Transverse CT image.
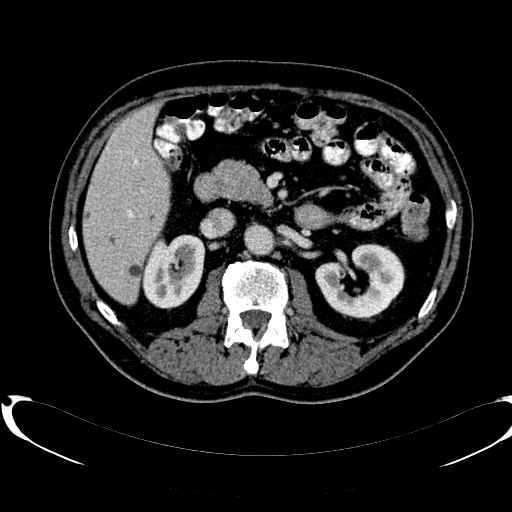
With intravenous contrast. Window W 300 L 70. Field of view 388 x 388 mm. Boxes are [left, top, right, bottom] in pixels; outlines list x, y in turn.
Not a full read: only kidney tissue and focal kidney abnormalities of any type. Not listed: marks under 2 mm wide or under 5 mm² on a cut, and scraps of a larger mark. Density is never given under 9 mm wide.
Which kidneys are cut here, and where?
Right kidney tissue: [142, 233, 208, 310], cut through its upper pole. The left renal parenchyma is at [313, 242, 406, 320].
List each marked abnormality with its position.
No focal abnormality is marked in either kidney on this image.